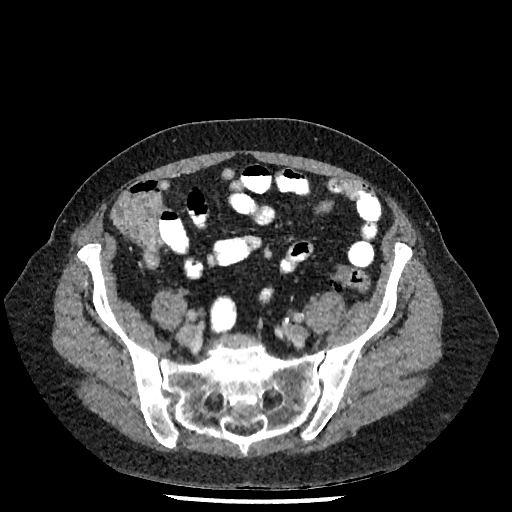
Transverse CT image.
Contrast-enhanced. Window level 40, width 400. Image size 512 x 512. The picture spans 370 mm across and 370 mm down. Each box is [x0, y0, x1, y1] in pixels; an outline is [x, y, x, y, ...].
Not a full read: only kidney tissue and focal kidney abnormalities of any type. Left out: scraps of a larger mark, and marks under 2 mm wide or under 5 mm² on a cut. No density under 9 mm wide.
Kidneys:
No kidney is on this slice, which lies about 6 cm below the level of the kidneys.